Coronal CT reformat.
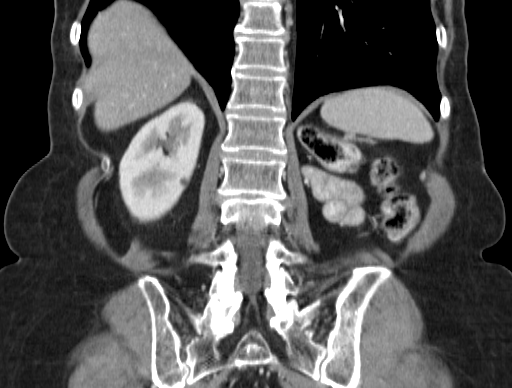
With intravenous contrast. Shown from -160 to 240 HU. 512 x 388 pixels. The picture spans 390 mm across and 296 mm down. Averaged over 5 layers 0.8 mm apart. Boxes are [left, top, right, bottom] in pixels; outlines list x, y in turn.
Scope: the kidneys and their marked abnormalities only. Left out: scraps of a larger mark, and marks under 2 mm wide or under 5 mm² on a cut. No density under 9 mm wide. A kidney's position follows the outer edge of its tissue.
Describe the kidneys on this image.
Right kidney tissue: outline [185, 101, 191, 101, 200, 109, 204, 120, 201, 144, 193, 172, 189, 179, 183, 178, 180, 181, 180, 183, 183, 186, 182, 193, 173, 207, 167, 213, 155, 220, 139, 221, 126, 205, 122, 195, 120, 185, 120, 166, 122, 158, 131, 142, 144, 125, 170, 108]. There is no left kidney.
Abnormality of the right kidney, lower pole, 6 mm, at [130, 216, 139, 225]. Abnormality of the right kidney, medial interpolar region, 7 mm, at [179, 176, 190, 188].
Impression: two marked abnormalities on this image.